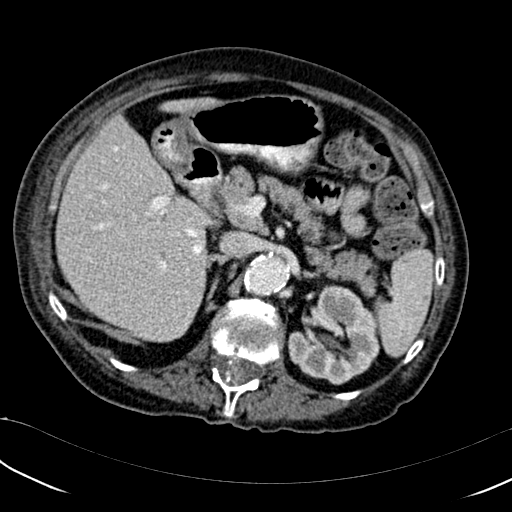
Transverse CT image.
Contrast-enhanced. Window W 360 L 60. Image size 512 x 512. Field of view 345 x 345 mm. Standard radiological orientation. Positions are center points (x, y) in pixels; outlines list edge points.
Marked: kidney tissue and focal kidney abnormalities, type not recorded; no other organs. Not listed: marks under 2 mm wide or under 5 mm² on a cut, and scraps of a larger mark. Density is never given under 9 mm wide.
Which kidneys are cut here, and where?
The right kidney is absent. Left kidney tissue: outline (328, 286) (338, 286) (339, 288) (349, 289) (361, 300) (362, 305) (370, 312) (372, 324) (374, 325) (375, 329) (375, 337) (377, 338) (378, 343) (378, 353) (374, 361) (372, 362) (370, 368) (367, 371) (363, 372) (362, 374) (351, 378) (346, 383) (341, 384) (343, 385) (334, 385) (325, 378) (312, 377) (311, 375) (306, 374) (301, 370) (299, 365) (295, 364) (292, 361) (291, 354) (289, 353) (289, 335) (292, 332) (298, 331) (309, 337) (314, 343) (318, 344) (323, 349) (331, 352) (336, 359) (339, 359) (341, 356) (344, 358) (347, 357) (346, 350) (349, 349) (350, 341) (346, 334) (346, 326) (341, 324) (340, 322) (331, 321) (330, 319) (325, 318) (324, 316) (321, 316) (316, 312) (318, 309) (319, 294).
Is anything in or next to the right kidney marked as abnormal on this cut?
No.
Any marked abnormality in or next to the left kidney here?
No. The left kidney shows no marked focal lesion here.